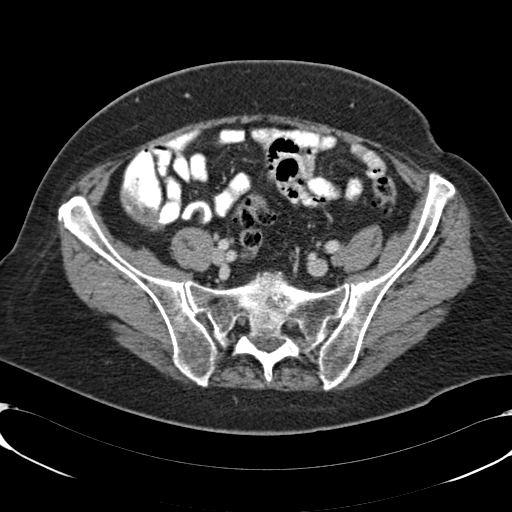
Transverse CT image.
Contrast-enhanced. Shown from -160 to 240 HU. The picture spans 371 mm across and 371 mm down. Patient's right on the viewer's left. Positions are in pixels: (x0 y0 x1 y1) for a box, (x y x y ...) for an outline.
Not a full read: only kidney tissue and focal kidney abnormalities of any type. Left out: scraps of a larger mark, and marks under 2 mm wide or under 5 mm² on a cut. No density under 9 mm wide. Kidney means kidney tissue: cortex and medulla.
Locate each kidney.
This slice is about 7 cm below the level of the kidneys and shows no kidney.
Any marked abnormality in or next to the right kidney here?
No.
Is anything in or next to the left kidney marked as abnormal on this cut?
No.